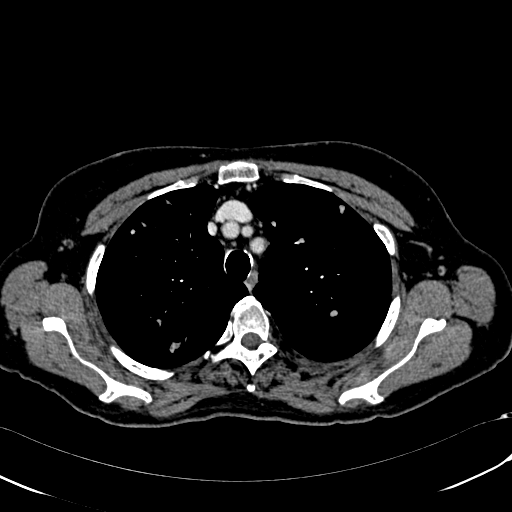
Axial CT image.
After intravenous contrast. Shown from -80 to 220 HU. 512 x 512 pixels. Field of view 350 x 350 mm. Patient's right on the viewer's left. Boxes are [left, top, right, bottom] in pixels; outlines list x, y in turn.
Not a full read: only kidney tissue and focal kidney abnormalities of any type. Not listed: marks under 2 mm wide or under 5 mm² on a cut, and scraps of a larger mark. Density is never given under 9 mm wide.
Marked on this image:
This slice is roughly 21 cm above the level of the kidneys and shows no kidney.